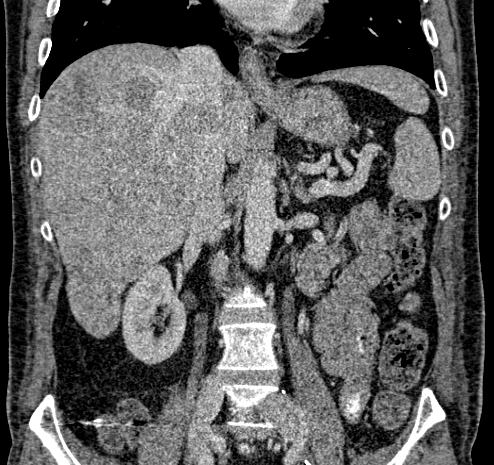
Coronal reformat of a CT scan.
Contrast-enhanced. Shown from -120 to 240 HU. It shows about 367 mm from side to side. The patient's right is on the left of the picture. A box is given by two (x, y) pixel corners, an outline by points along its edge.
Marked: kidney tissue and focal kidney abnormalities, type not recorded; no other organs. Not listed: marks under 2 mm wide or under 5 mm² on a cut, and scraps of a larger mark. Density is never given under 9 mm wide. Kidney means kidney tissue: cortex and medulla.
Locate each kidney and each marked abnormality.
The right renal parenchyma is at (120, 264)-(189, 366). The left kidney is not seen on this cut.
The right kidney shows no marked lesion here.